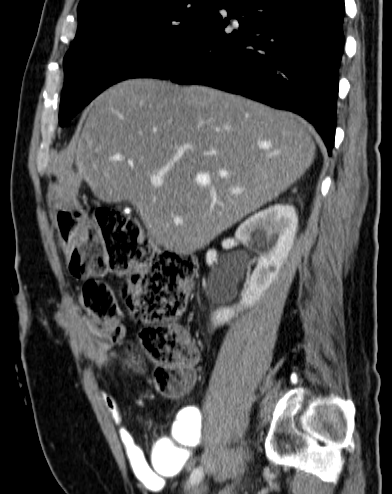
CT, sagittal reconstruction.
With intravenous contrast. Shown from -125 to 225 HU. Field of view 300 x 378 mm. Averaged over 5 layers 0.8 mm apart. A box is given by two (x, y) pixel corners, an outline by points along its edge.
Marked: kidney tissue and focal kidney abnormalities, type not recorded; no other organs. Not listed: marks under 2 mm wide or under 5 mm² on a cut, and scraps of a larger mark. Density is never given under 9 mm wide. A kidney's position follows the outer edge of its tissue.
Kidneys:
Right kidney tissue: in two parts, outline (222, 307) (233, 307) (234, 313) (232, 317) (227, 322) (224, 322) (222, 324) (219, 324) (215, 321) (214, 314) (218, 309) (220, 309) and outline (277, 202) (290, 204) (295, 208) (297, 215) (297, 230) (295, 239) (292, 243) (291, 249) (286, 259) (279, 270) (276, 271) (274, 267) (270, 268) (271, 272) (276, 272) (270, 287) (257, 302) (247, 305) (241, 302) (242, 291) (247, 280) (253, 273) (257, 265) (259, 254) (265, 251) (269, 245) (265, 236) (266, 232) (263, 230) (257, 230) (253, 234) (249, 240) (250, 242) (246, 243) (241, 242) (239, 239) (236, 238) (236, 232) (240, 225) (250, 216) (257, 212) (260, 212).
5 x 4 mm lesion of the right kidney, at (269, 265)-(277, 273).